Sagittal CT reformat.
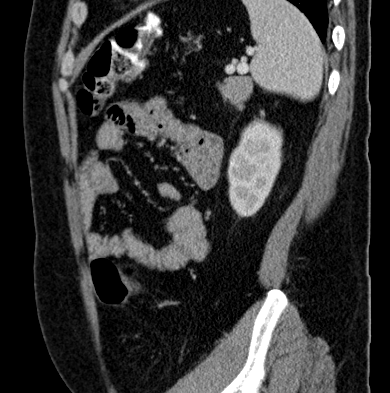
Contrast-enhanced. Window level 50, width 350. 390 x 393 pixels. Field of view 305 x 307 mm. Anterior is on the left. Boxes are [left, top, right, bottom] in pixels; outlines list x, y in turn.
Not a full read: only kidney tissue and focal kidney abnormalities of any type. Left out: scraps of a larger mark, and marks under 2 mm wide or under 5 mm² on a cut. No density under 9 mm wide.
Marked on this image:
Left kidney tissue: outline [257, 119, 261, 119, 271, 125, 276, 126, 282, 132, 283, 147, 281, 168, 274, 186, 264, 205, 253, 217, 242, 218, 237, 215, 229, 200, 229, 184, 227, 175, 228, 164, 230, 156, 237, 147, 245, 127, 252, 121].
The left kidney shows no marked focal lesion here.